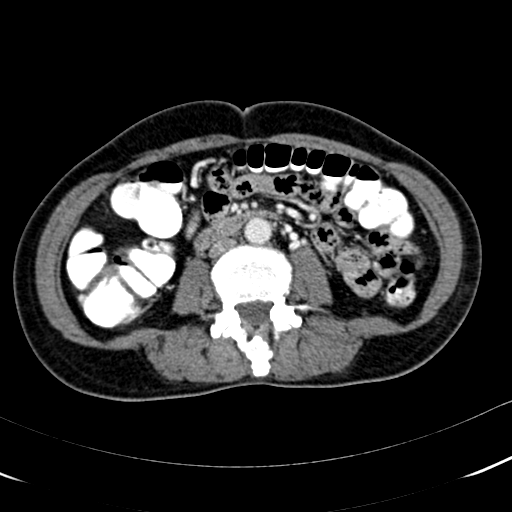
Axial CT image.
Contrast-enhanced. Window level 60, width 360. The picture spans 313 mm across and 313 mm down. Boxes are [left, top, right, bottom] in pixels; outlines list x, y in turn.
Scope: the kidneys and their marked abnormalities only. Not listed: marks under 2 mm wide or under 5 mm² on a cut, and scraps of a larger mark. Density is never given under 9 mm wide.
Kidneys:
No kidney is on this slice, which lies less than 3 cm below the level of the kidneys.